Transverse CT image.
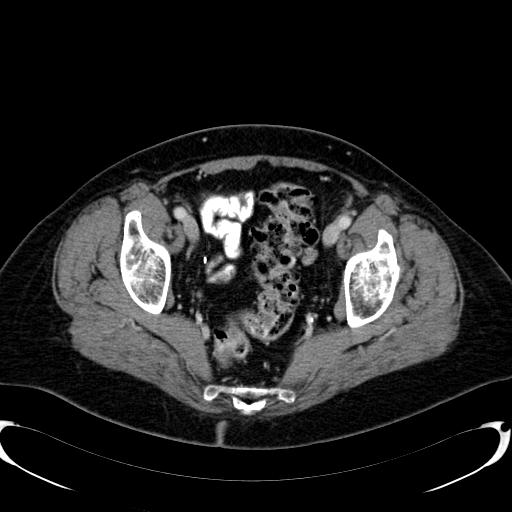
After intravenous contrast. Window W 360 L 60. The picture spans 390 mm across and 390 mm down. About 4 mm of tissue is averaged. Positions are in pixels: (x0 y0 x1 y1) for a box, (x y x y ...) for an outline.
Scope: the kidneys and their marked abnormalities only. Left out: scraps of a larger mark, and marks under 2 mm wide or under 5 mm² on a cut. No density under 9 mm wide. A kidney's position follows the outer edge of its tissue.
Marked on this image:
This slice is about 13 cm below the level of the kidney and shows no kidney.